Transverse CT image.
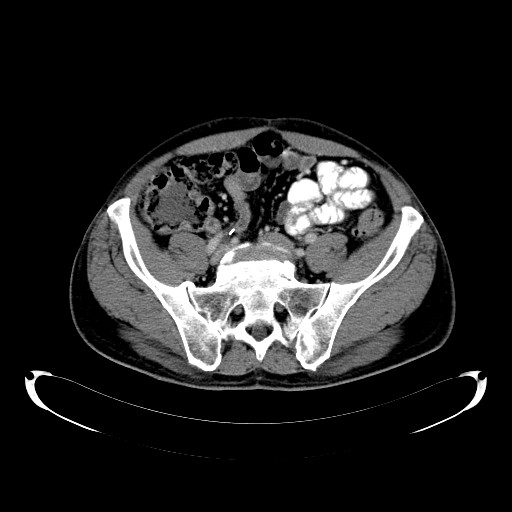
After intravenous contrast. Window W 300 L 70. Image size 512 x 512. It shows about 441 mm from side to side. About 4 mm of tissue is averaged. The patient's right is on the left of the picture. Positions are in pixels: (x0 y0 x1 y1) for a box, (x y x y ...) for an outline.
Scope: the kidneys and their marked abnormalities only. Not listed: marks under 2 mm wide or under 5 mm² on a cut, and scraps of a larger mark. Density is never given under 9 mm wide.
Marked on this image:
No kidney is on this slice, which lies roughly 6 cm below the level of the kidneys.